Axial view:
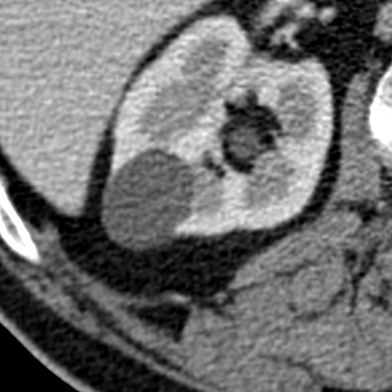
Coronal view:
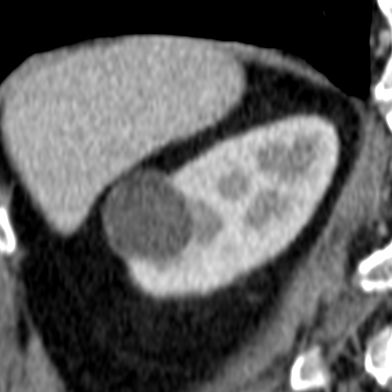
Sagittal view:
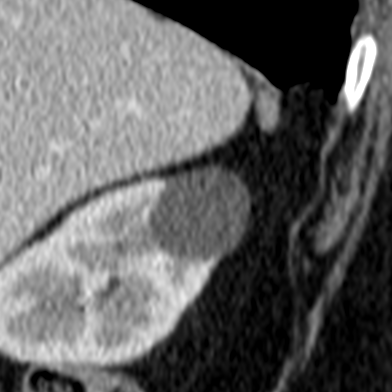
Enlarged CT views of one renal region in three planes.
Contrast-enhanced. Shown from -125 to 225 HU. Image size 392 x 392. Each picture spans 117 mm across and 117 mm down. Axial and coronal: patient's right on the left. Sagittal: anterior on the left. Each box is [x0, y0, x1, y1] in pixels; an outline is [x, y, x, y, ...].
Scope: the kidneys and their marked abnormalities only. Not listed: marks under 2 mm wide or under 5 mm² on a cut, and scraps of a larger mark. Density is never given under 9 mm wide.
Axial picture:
Right kidney tissue: outline [205, 18, 215, 18, 216, 20, 218, 18, 228, 18, 236, 21, 244, 31, 245, 46, 247, 48, 234, 92, 234, 102, 231, 104, 226, 103, 224, 96, 223, 100, 223, 124, 220, 129, 220, 134, 223, 139, 223, 159, 221, 164, 224, 167, 243, 165, 247, 161, 247, 156, 254, 149, 267, 144, 269, 141, 274, 124, 271, 118, 255, 102, 253, 91, 258, 75, 272, 61, 282, 61, 284, 63, 291, 61, 317, 62, 328, 81, 330, 135, 328, 137, 328, 148, 325, 151, 320, 175, 314, 185, 312, 196, 304, 204, 303, 208, 289, 219, 259, 230, 235, 230, 233, 232, 214, 232, 209, 235, 173, 236, 172, 231, 175, 225, 191, 212, 191, 201, 196, 193, 196, 175, 178, 157, 157, 147, 144, 152, 128, 163, 116, 175, 108, 175, 108, 166, 116, 144, 116, 123, 129, 91, 137, 83, 143, 72, 178, 37, 182, 36, 194, 23].
Focal abnormality of the right kidney, posterolateral part, 3.1 x 2.6 cm, at [103, 145, 198, 248]; attenuation near 10 HU, close to water in density, hypodense to the adjacent parenchyma (105 HU).
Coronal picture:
Right kidney tissue: outline [294, 116, 325, 117, 335, 128, 338, 138, 338, 153, 335, 160, 335, 169, 322, 193, 314, 214, 304, 224, 290, 244, 278, 256, 216, 290, 188, 293, 171, 300, 163, 300, 152, 296, 143, 290, 132, 276, 129, 262, 166, 261, 173, 259, 190, 239, 195, 228, 192, 213, 185, 201, 173, 189, 171, 177, 178, 172, 180, 167, 188, 164, 219, 142, 231, 140, 255, 126, 271, 125, 276, 121, 287, 120].
The right kidney has a focal abnormality of 2.8 x 2.7 cm, lateral part, at [103, 169, 197, 264].
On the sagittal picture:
Right kidney tissue: outline [163, 179, 166, 179, 166, 188, 151, 215, 148, 228, 149, 232, 161, 246, 165, 247, 171, 255, 181, 261, 216, 260, 197, 299, 184, 310, 183, 317, 173, 327, 165, 340, 133, 361, 69, 363, 61, 361, 14, 361, 7, 357, 0, 350, 0, 267, 13, 260, 21, 251, 48, 235, 55, 226, 72, 213, 114, 195, 135, 182].
Focal abnormality of the right kidney, posterior part, 3.2 x 2.7 cm, at [146, 164, 249, 263].
The focal abnormality at [103, 145, 198, 248] (axial), [103, 169, 197, 264] (coronal) and [146, 164, 249, 263] (sagittal) is one and the same: right kidney, 27 mm wide, 30 mm deep and 28 mm tall on these cuts.